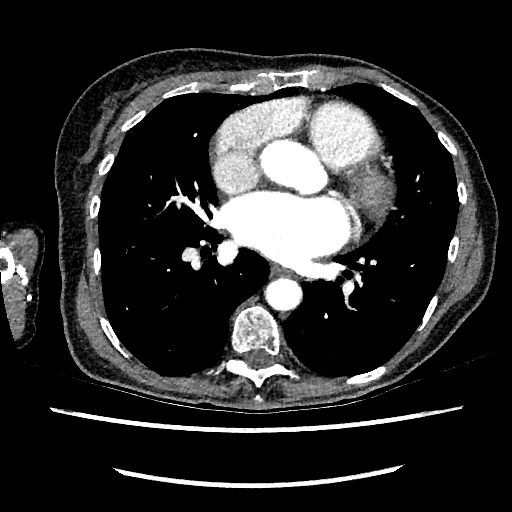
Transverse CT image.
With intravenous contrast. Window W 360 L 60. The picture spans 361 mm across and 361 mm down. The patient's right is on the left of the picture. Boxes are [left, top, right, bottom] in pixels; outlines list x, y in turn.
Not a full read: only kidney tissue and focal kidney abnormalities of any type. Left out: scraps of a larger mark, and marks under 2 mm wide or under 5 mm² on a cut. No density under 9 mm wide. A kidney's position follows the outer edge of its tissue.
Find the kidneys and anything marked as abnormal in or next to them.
The slice lies above the level of the kidneys, by roughly 7 cm; no kidney tissue is cut.